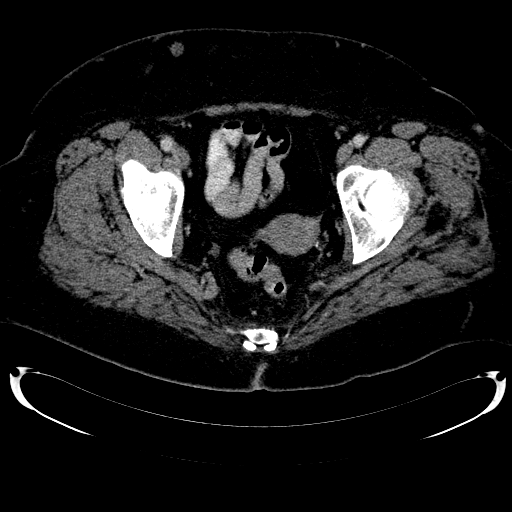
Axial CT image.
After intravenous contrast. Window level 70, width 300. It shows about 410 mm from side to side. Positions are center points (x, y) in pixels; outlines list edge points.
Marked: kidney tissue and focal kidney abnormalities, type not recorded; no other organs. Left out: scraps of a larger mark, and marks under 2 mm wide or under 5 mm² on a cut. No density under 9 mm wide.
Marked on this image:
This slice is roughly 13 cm below the level of the kidney and shows no kidney.